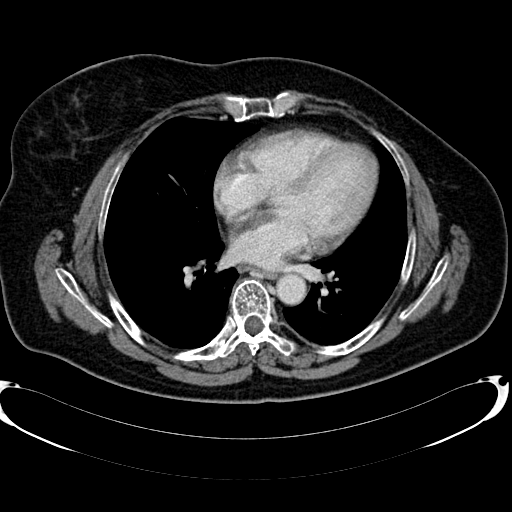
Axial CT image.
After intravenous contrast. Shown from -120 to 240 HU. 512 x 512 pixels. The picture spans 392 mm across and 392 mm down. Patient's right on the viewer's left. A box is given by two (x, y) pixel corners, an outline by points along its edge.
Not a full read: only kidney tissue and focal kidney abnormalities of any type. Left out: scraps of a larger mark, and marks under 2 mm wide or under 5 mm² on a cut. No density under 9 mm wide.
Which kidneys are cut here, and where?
The slice lies above the level of the kidneys, by about 10 cm; no kidney tissue is cut.
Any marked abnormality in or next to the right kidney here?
No.
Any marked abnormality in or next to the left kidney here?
No.